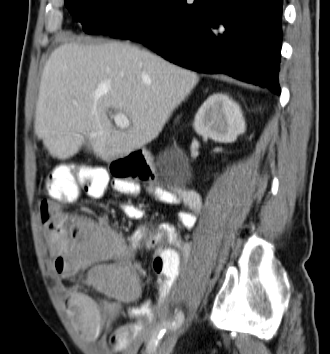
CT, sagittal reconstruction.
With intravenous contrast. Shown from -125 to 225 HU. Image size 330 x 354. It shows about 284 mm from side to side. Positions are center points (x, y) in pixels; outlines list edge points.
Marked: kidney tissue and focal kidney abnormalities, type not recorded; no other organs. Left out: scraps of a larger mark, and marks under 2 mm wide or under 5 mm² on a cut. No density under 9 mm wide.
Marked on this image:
Right kidney tissue: outline (214, 92) (229, 92) (230, 96) (242, 108) (243, 117) (245, 120) (245, 132) (243, 134) (240, 134) (236, 141) (231, 143) (218, 143) (211, 139) (200, 136) (194, 126) (193, 120) (198, 108).
36 x 27 mm focal lesion of the right kidney, at center (173, 166); separate from the kidney tissue on this cut, joined to it elsewhere; average density 10 HU, near water density.